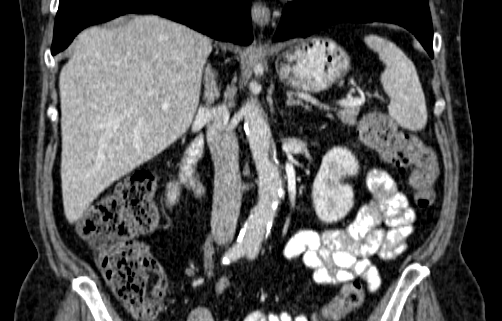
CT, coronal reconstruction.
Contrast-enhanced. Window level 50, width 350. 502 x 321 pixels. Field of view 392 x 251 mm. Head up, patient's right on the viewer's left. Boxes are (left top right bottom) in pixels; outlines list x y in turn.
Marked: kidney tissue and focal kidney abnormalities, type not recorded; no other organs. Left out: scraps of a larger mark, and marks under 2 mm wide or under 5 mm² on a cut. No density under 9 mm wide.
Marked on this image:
The right renal parenchyma is at (163 180 181 206). Left kidney tissue: (311 146 360 225).
No focal abnormality is marked in the right kidney on this image.